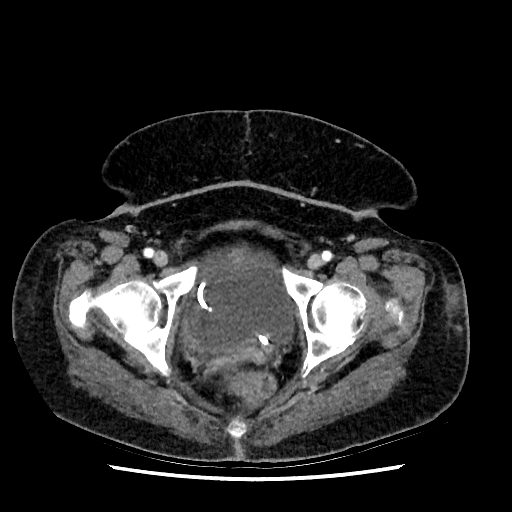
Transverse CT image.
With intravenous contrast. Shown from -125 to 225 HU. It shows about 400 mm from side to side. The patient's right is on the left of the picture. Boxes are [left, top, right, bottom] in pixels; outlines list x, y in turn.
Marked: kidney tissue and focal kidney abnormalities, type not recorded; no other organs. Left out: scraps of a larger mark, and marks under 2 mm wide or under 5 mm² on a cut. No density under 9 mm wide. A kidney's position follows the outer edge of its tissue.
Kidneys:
The slice lies below the level of the kidneys, by roughly 14 cm; no kidney tissue is cut.